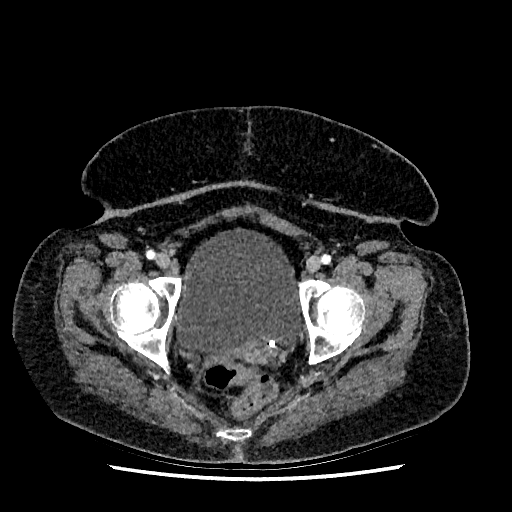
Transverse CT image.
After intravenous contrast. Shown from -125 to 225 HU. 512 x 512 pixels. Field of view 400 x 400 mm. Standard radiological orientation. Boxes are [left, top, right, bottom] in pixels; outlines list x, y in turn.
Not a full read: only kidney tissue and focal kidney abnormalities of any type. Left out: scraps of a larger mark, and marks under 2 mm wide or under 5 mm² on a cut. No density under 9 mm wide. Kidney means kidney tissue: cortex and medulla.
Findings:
This slice is about 13 cm below the level of the kidneys and shows no kidney.